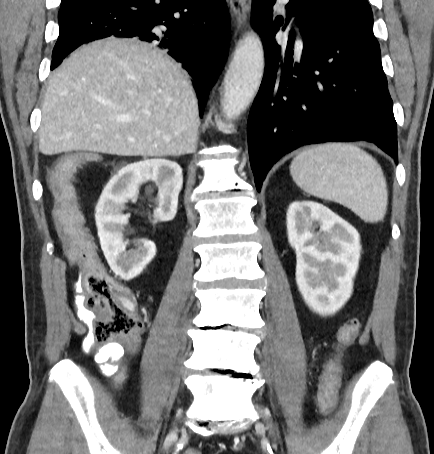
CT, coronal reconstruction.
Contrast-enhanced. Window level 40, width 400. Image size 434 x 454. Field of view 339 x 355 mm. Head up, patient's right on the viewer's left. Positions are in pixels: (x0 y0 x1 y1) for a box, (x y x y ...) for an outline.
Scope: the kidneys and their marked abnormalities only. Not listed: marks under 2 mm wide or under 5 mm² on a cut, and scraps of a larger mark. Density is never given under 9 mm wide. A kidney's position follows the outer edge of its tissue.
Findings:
Right kidney tissue: outline (147 158 167 159 175 161 179 164 183 174 183 181 182 189 178 197 178 212 177 215 170 221 163 222 154 219 152 217 152 213 157 205 158 190 154 186 155 184 153 182 143 182 141 184 138 197 132 198 123 211 130 217 124 227 123 235 125 237 126 245 129 249 131 249 137 245 137 243 135 240 137 238 147 238 154 243 156 253 140 274 131 280 124 280 120 278 110 267 103 253 97 233 98 230 95 222 95 209 103 187 108 183 114 174 123 166 132 162 145 160). Left kidney tissue: outline (296 201 313 201 327 206 348 221 360 233 362 252 359 258 359 264 354 284 354 291 341 309 334 316 331 317 319 316 301 296 300 291 296 285 296 254 288 242 286 232 287 209 290 204).
No focal abnormality is marked in either kidney on this image.